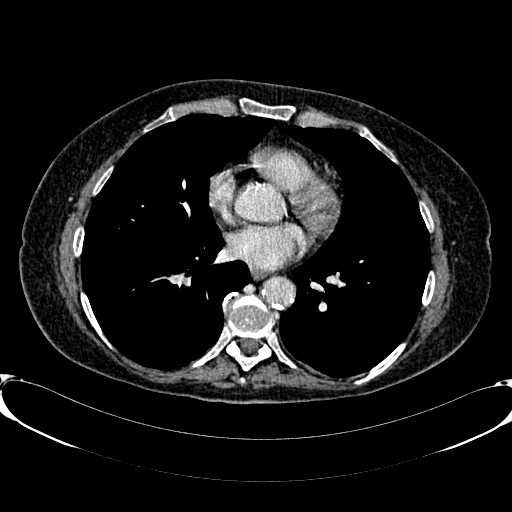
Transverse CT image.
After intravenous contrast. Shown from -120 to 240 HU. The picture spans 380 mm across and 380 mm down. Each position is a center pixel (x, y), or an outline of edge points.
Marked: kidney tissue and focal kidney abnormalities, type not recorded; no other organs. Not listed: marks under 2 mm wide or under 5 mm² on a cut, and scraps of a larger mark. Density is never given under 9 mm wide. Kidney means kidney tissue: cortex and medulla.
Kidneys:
This slice is about 14 cm above the level of the kidney and shows no kidney.